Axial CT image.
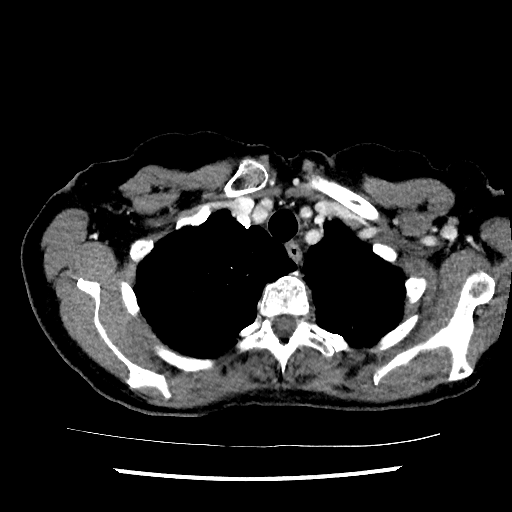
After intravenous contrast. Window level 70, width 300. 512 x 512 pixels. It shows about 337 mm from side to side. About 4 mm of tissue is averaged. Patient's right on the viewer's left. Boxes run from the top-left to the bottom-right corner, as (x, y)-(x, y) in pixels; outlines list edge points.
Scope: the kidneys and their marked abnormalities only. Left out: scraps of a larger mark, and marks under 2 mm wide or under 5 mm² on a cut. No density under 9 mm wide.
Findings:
The slice lies above the level of the kidneys, by about 24 cm; no kidney tissue is cut.